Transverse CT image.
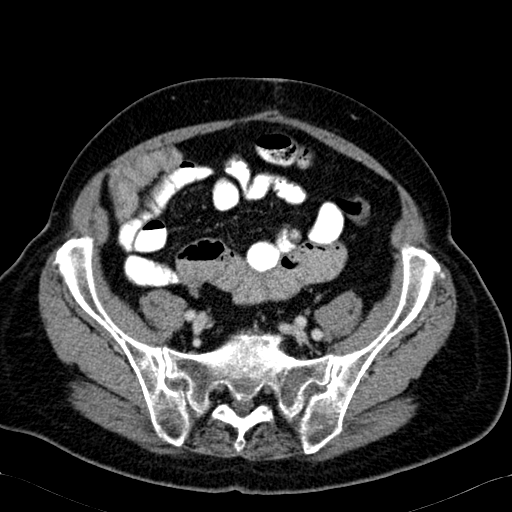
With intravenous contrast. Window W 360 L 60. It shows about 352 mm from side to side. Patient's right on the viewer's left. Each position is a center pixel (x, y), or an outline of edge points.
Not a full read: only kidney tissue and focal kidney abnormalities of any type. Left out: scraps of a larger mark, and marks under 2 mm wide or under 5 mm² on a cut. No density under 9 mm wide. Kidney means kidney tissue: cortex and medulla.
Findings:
No kidney is on this slice, which lies about 7 cm below the level of the kidney.